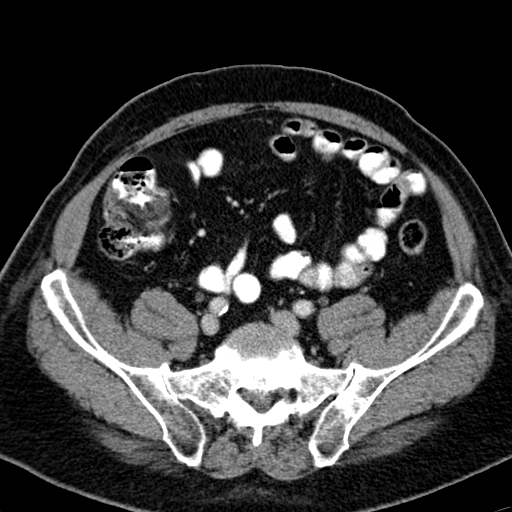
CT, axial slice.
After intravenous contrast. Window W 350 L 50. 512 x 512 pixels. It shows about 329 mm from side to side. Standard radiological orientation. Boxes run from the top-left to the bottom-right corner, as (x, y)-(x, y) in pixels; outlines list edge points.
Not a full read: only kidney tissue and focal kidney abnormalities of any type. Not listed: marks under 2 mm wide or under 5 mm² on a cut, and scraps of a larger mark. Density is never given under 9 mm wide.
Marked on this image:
No kidney is on this slice, which lies about 6 cm below the level of the kidneys.